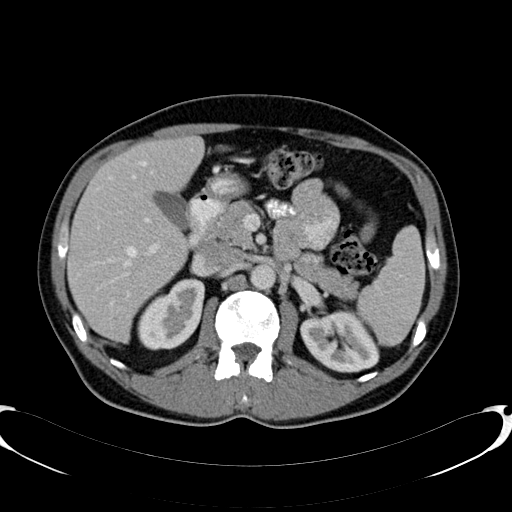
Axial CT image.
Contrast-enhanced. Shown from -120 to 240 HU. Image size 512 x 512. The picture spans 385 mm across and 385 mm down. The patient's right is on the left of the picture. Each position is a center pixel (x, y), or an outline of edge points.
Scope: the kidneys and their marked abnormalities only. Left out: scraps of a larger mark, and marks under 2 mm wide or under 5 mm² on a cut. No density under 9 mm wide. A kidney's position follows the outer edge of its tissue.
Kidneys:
Right kidney tissue: outline (184, 279) (200, 280) (204, 283) (205, 286) (205, 296) (203, 301) (201, 319) (198, 327) (194, 334) (193, 333) (187, 341) (179, 346) (176, 346) (173, 349) (150, 349) (141, 341) (139, 337) (139, 323) (144, 313) (156, 299) (162, 296) (168, 296) (171, 291) (171, 288) (183, 281); the slice crosses its upper pole. Left kidney tissue: outline (335, 312) (348, 312) (354, 315) (362, 323) (378, 348) (379, 357) (375, 366) (363, 369) (361, 371) (341, 372) (330, 369) (323, 365) (309, 351) (301, 335) (301, 326) (304, 321) (310, 318) (328, 317).
No focal lesion is recorded in either kidney on this cut.